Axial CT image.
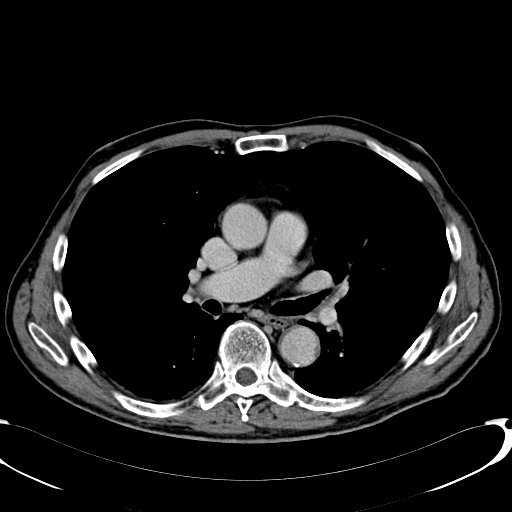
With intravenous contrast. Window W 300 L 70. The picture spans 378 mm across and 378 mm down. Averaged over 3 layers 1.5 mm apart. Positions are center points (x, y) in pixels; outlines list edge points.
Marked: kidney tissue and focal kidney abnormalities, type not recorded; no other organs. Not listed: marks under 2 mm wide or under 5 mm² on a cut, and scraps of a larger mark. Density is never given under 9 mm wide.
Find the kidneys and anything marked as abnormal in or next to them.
No kidney is on this slice, which lies roughly 17 cm above the level of the kidneys.